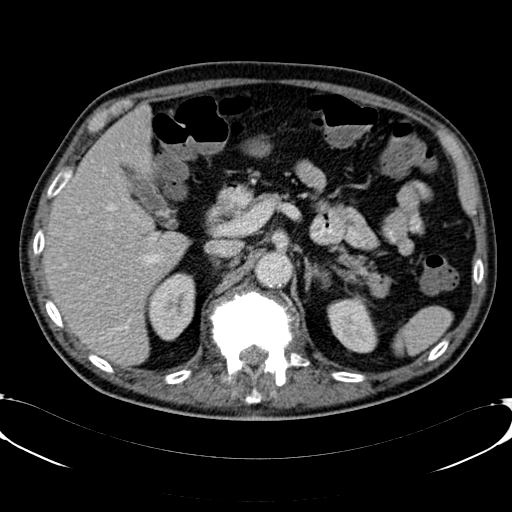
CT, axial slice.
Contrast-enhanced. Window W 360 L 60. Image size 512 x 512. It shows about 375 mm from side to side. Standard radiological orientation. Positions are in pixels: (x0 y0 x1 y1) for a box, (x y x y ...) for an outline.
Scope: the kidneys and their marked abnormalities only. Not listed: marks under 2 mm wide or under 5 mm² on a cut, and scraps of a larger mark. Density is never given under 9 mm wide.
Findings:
The right renal parenchyma is at (147 272 198 341); the slice crosses its upper third. Left kidney (326 297 379 356); the slice crosses its upper third.
No focal abnormality is marked in either kidney on this image.